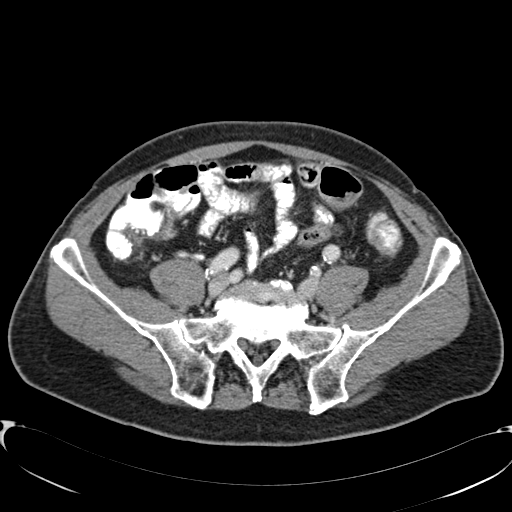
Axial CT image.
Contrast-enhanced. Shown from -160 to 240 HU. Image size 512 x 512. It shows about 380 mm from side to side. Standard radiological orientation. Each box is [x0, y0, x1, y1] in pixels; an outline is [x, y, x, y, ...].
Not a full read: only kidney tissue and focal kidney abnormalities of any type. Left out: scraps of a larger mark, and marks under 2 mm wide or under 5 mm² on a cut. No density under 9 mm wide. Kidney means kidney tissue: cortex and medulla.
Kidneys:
No kidney is on this slice, which lies roughly 8 cm below the level of the kidney.